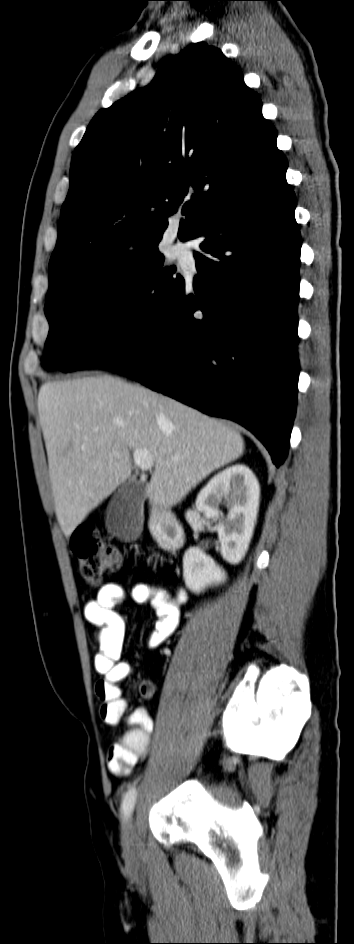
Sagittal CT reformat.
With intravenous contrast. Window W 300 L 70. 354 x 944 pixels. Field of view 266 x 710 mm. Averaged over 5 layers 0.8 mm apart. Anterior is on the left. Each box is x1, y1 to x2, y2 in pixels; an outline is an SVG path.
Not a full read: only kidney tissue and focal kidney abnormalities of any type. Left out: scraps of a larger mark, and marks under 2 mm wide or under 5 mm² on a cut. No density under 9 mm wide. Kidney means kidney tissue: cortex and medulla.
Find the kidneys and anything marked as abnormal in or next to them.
Right kidney tissue: in two parts, outline M190 547H199L219 564L226 574V580L223 584L208 587L203 591H193L185 584L183 576V556L185 551Z and outline M232 465H247L255 474L261 491L260 503L255 517V526L252 532L251 540L248 544V548L245 551L243 558L236 563H230L220 553L221 542L219 537V530L227 523L226 522L228 510L223 505H222L219 509L218 517L209 518L200 512L196 506L198 493L221 471L227 469Z.
The right kidney shows no marked lesion here.